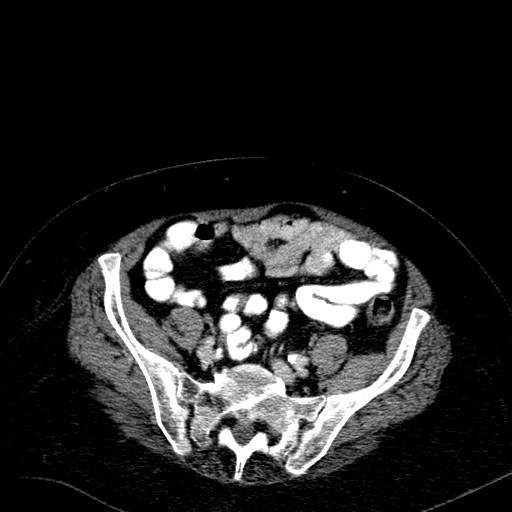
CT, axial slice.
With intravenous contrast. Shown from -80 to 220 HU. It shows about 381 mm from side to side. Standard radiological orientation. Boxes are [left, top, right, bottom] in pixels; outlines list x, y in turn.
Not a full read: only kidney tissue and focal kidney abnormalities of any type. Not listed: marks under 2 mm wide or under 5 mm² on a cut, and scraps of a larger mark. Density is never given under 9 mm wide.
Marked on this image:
The slice lies below the level of the kidneys, by about 7 cm; no kidney tissue is cut.